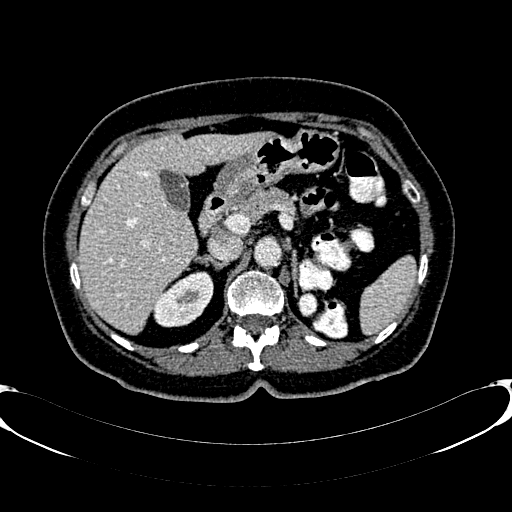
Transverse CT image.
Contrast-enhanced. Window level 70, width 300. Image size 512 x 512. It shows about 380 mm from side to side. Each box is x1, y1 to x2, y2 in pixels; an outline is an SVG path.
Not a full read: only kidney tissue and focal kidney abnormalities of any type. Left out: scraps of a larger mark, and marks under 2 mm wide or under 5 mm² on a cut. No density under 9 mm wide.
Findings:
Right kidney tissue: outline M196 270H202L210 276L214 288L213 297L204 313L198 319L185 326L168 327L157 323L154 319V310L160 296L175 283Z, cut through its upper third. The left kidney is not seen on this cut.
No focal abnormality is marked in the right kidney on this image.